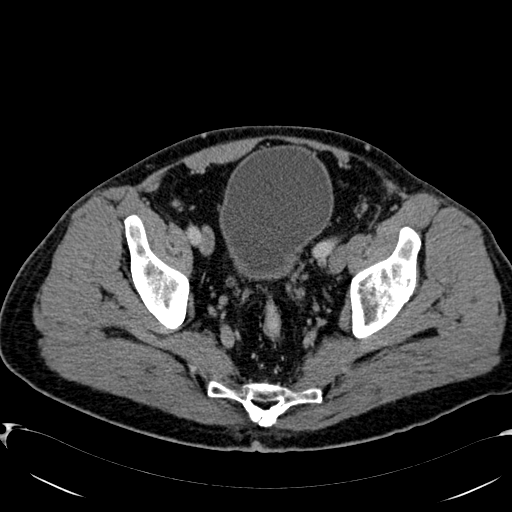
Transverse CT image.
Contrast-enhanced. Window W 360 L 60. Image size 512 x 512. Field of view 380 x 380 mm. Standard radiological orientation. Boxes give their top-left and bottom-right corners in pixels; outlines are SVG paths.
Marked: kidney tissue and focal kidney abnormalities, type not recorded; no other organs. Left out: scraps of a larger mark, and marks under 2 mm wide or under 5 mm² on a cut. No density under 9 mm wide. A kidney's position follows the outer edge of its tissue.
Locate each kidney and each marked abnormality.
This slice is roughly 14 cm below the level of the kidney and shows no kidney.